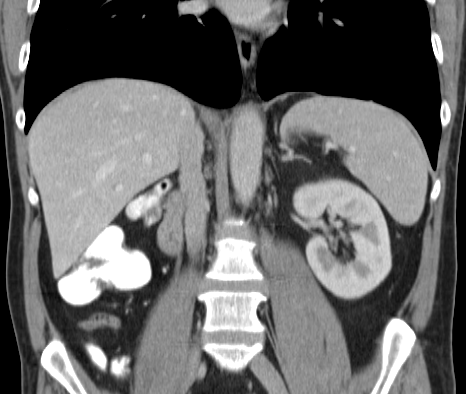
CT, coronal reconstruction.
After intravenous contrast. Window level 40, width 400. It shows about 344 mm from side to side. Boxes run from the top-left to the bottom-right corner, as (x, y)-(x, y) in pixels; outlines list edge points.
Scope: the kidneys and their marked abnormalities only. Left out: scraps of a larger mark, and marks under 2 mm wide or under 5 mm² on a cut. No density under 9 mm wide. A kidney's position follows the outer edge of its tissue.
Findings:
The right renal fossa holds no kidney. Left kidney (292, 179)-(394, 302).
No abnormality is recorded in the left kidney on this cut.